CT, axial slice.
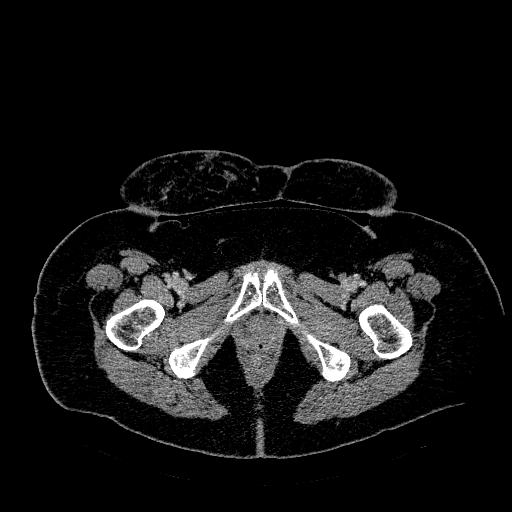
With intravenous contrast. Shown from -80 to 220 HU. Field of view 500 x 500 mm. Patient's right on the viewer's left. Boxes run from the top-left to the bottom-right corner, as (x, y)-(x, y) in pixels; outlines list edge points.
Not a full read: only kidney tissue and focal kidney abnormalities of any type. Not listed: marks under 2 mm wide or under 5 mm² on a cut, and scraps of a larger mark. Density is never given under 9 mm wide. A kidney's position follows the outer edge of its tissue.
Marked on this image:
No kidney is on this slice, which lies about 25 cm below the level of the kidneys.